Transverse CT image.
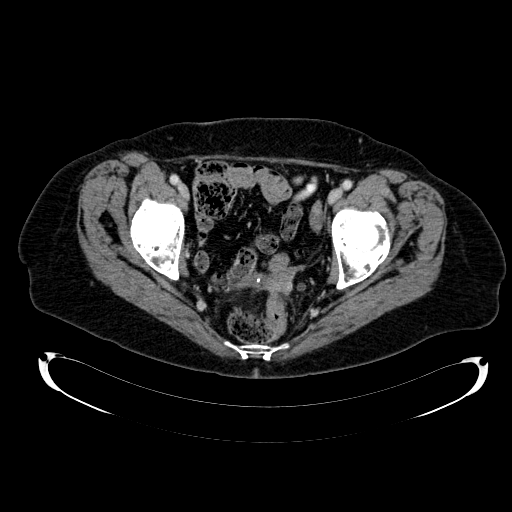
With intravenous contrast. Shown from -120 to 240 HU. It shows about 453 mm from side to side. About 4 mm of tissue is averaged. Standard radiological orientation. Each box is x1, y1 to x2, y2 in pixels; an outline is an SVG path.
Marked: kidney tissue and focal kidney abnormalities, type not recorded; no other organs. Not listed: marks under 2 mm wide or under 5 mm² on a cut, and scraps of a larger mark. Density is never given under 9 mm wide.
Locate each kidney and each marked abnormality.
No kidney is on this slice, which lies about 13 cm below the level of the kidneys.